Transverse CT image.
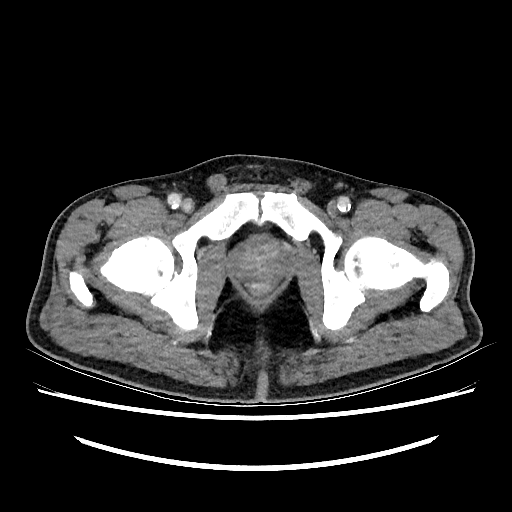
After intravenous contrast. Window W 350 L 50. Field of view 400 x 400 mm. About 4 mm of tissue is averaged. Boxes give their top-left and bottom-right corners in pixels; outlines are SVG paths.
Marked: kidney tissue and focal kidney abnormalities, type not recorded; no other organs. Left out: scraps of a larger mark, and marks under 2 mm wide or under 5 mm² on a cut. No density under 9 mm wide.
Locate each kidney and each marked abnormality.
No kidney is on this slice, which lies roughly 18 cm below the level of the kidneys.